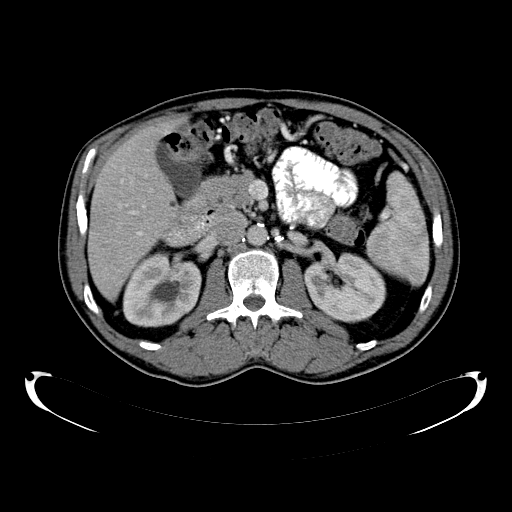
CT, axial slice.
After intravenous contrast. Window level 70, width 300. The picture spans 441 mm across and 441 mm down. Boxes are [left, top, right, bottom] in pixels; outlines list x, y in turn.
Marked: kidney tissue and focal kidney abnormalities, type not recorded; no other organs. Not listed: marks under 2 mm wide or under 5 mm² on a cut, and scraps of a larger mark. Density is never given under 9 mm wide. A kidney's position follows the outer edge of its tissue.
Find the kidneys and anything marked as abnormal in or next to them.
Right kidney [121, 251, 203, 328]. Left kidney [303, 251, 387, 324].
No lesion is recorded in either kidney on this cut.